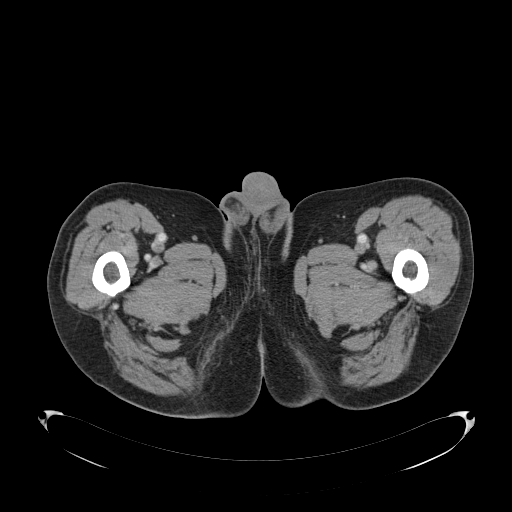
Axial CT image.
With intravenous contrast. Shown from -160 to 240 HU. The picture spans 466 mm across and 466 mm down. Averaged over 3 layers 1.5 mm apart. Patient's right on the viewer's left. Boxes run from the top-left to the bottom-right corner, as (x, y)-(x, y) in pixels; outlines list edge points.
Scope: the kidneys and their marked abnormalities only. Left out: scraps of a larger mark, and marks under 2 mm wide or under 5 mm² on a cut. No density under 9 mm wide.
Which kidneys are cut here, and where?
This slice is about 31 cm below the level of the kidneys and shows no kidney.
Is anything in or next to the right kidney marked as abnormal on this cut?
No.
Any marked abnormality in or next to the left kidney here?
No.